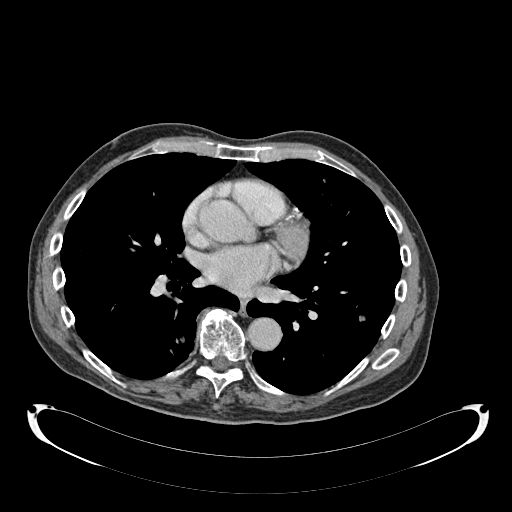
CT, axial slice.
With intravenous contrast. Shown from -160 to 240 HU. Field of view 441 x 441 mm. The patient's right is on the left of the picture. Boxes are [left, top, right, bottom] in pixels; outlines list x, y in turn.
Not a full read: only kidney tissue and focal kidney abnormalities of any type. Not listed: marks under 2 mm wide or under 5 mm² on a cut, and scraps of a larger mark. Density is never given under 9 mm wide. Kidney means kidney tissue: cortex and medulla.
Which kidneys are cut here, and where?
No kidney is on this slice, which lies roughly 10 cm above the level of the kidneys.
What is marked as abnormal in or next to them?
None.